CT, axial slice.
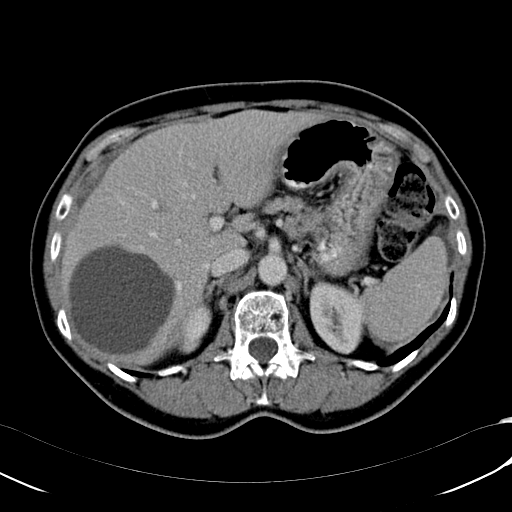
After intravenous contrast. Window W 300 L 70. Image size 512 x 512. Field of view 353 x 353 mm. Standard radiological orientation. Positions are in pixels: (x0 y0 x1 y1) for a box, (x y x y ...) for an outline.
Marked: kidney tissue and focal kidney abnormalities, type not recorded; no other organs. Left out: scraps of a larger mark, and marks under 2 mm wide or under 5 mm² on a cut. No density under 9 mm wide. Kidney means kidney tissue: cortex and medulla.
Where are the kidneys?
Right kidney tissue: outline (200 308 208 309 211 314 208 331 206 329 203 334 199 345 193 350 187 352 183 349 182 346 182 338 183 337 182 331 184 326 190 320 195 311), at the level of its upper pole. Left kidney tissue: outline (320 284 328 284 341 288 353 296 362 306 363 328 359 343 357 347 349 354 342 354 328 346 314 327 310 314 310 293 315 286), at the level of its upper pole.
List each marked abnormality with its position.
No focal abnormality is recorded in either kidney on this cut.